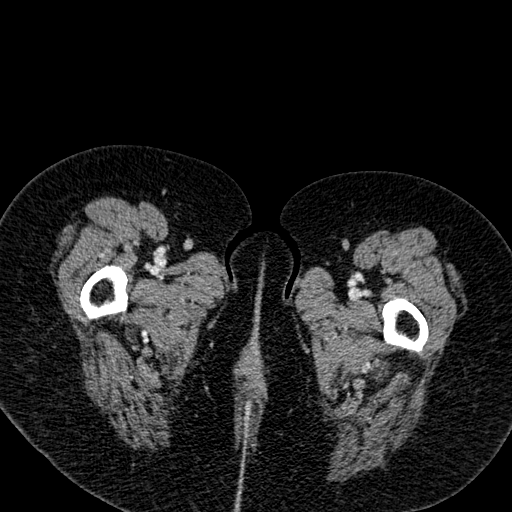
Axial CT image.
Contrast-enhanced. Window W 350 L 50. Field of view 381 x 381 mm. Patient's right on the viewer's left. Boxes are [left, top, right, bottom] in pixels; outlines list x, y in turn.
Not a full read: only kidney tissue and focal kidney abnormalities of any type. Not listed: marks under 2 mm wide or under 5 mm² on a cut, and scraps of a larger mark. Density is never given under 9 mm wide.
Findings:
No kidney is on this slice, which lies about 22 cm below the level of the kidneys.